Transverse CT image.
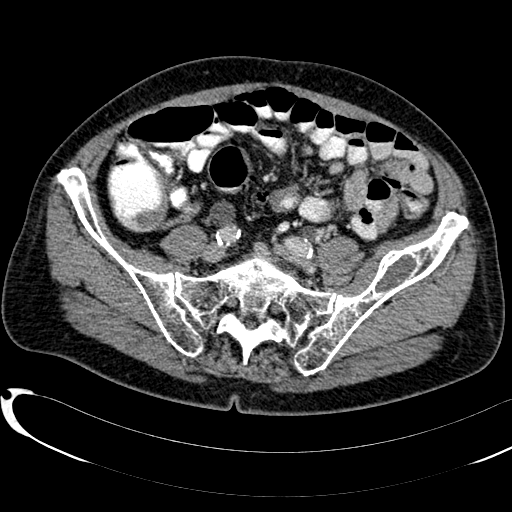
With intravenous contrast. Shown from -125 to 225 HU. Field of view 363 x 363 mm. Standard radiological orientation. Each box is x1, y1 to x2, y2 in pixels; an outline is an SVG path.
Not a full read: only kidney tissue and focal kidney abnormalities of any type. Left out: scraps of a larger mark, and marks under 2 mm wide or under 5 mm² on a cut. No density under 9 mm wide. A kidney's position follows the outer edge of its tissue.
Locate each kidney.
This slice is roughly 3 cm below the level of the kidneys and shows no kidney.
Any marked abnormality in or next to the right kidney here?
No.
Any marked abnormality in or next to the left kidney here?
No.